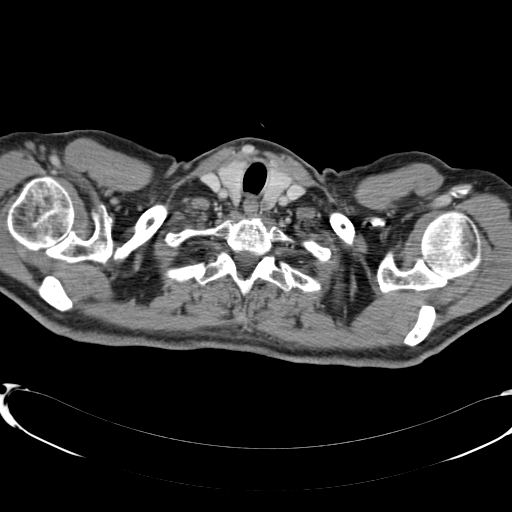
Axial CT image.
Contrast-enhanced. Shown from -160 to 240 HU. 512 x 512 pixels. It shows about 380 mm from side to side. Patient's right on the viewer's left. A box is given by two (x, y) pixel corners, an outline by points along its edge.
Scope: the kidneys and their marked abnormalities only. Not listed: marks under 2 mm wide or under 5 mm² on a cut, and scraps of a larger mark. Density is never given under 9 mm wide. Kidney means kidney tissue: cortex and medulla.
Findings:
The slice lies above the level of the kidney, by roughly 32 cm; no kidney tissue is cut.